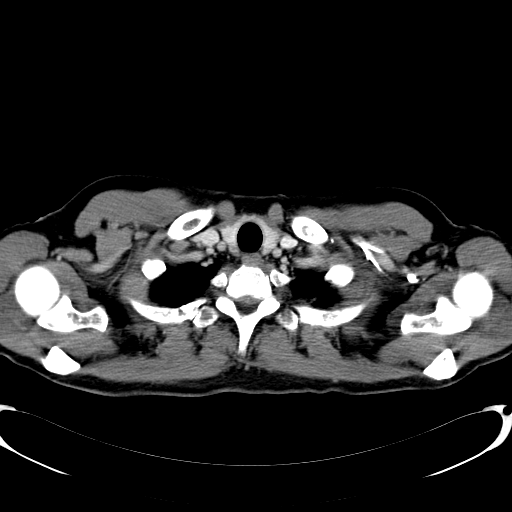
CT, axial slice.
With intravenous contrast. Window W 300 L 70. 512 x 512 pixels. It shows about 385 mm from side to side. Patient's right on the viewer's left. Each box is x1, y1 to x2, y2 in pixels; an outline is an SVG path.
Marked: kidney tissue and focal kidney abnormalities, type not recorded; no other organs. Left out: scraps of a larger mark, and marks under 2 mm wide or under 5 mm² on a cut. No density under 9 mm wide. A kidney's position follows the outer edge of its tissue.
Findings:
This slice is roughly 30 cm above the level of the kidneys and shows no kidney.